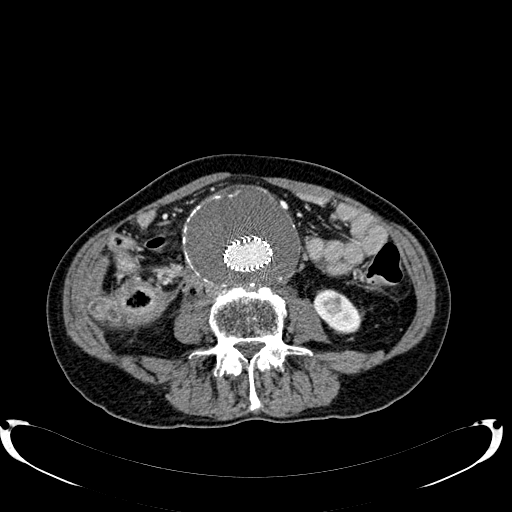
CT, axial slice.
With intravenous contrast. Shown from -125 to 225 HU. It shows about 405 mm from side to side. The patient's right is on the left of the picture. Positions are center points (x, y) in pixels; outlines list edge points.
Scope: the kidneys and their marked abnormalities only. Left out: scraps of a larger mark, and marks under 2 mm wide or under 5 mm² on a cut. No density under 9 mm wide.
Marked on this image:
The right kidney is not seen on this cut. Left kidney tissue: outline (324, 290) (334, 290) (343, 293) (353, 303) (359, 311) (360, 315) (362, 316) (362, 324) (360, 325) (357, 331) (351, 332) (350, 334) (344, 334) (343, 332) (339, 332) (332, 329) (325, 321) (321, 319) (315, 307) (315, 298) (317, 293), at the level of its lower pole.
| Finding | Site and notes | Size | Density | Location |
|---|---|---|---|---|
| lesion, left kidney | only its edge is cut here | - | - | center (338, 301) |